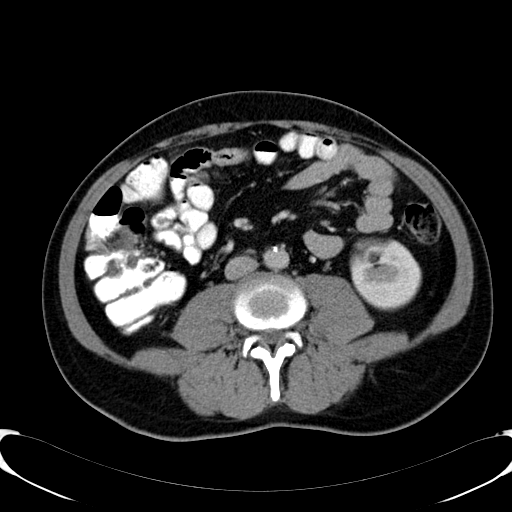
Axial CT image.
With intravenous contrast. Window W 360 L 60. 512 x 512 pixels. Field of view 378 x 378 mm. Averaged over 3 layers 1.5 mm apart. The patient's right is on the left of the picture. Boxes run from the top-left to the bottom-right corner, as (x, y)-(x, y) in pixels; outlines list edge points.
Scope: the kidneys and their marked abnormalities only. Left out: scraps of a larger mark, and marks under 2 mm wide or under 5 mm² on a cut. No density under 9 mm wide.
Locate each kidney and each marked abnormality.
The right kidney is not seen on this cut. Left kidney (350, 239)-(423, 311), at the level of its lower pole.
7 x 7 mm focal lesion of the left kidney, anteromedial part, at (368, 252)-(379, 263).